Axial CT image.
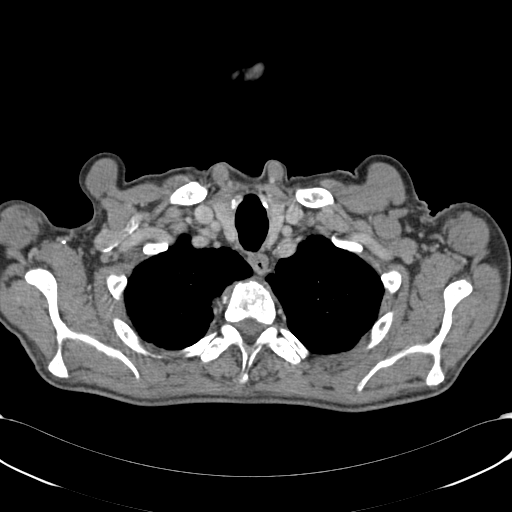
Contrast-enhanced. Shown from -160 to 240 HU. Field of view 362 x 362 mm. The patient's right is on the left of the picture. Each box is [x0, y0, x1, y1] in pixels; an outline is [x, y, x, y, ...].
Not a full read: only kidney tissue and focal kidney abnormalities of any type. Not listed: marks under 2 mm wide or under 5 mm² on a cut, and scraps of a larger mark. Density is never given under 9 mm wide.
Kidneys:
No kidney is on this slice, which lies roughly 27 cm above the level of the kidneys.